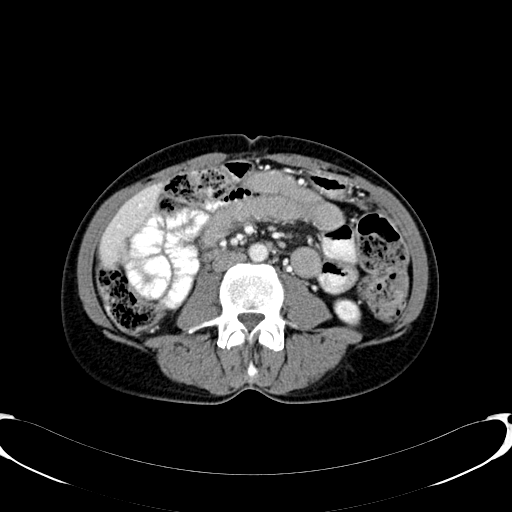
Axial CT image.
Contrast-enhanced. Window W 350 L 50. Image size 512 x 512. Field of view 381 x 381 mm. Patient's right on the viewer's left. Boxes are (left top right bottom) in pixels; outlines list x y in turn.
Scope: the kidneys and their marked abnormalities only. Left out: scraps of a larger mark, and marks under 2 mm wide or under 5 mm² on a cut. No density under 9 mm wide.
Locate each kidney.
No right kidney on this image. The left renal parenchyma is at (333 298 362 327), cut through its lower pole.
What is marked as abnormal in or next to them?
No focal abnormality is marked in the left kidney on this image.